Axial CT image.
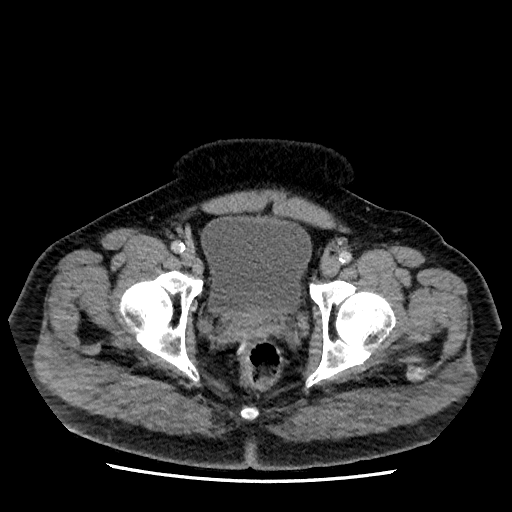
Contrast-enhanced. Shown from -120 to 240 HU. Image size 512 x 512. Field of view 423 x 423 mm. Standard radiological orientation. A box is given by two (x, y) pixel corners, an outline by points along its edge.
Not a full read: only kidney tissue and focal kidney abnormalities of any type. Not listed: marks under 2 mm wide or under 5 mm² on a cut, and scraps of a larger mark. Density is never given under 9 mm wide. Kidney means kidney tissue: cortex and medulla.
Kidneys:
The slice lies below the level of the kidneys, by about 13 cm; no kidney tissue is cut.